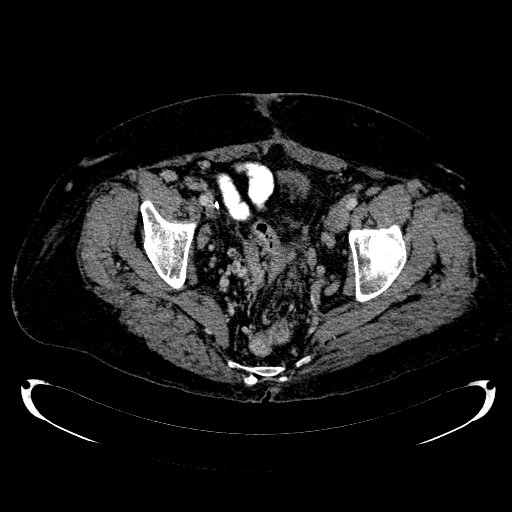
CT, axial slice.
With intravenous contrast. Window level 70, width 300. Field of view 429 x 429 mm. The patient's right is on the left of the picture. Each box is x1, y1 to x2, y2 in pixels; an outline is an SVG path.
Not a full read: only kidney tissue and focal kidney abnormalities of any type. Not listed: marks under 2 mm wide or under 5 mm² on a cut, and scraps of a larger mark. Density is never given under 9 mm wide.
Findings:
No kidney is on this slice, which lies roughly 14 cm below the level of the kidney.